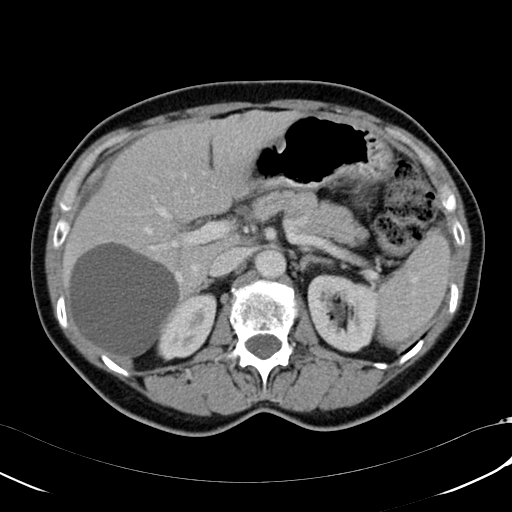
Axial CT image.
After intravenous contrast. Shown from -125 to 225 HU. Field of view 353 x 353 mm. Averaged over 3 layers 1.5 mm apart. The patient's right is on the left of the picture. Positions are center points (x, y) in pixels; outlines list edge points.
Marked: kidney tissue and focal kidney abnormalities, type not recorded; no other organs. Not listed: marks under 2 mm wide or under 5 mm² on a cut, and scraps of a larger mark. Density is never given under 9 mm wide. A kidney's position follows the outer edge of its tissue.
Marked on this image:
Right kidney tissue: outline (196, 297) (215, 298) (216, 311) (211, 331) (202, 345) (195, 352) (187, 357) (174, 357) (172, 359) (168, 359) (160, 353) (160, 342) (164, 332) (180, 307) (188, 300); the slice crosses its upper third. Left kidney tissue: outline (320, 276) (336, 276) (337, 278) (347, 279) (355, 284) (368, 287) (375, 294) (376, 317) (371, 339) (369, 343) (364, 345) (357, 351) (343, 351) (337, 349) (337, 347) (330, 345) (326, 342) (316, 328) (315, 322) (309, 308) (308, 295) (309, 286) (312, 280), at the level of its upper third.
No focal abnormality is marked in either kidney on this image.